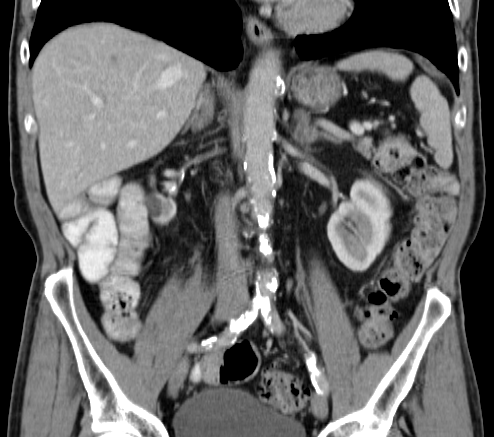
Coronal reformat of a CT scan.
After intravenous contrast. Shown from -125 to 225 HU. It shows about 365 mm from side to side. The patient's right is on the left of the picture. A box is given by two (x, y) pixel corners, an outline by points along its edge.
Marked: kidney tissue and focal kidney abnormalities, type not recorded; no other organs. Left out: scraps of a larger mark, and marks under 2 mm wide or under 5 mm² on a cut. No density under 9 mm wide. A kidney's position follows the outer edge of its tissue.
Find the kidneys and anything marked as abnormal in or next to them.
Right kidney tissue: outline (152, 187) (156, 189) (158, 193) (164, 197) (170, 197) (175, 203) (176, 213) (170, 221) (165, 223) (159, 223) (155, 221) (161, 214) (162, 202) (154, 193) (151, 192). Left kidney (325, 177)-(394, 274).
Abnormality of the right kidney, lateral part, 20 mm, at (141, 192)-(163, 220); average density 10 HU, close to water in density.
No abnormality is recorded in the left kidney on this cut.